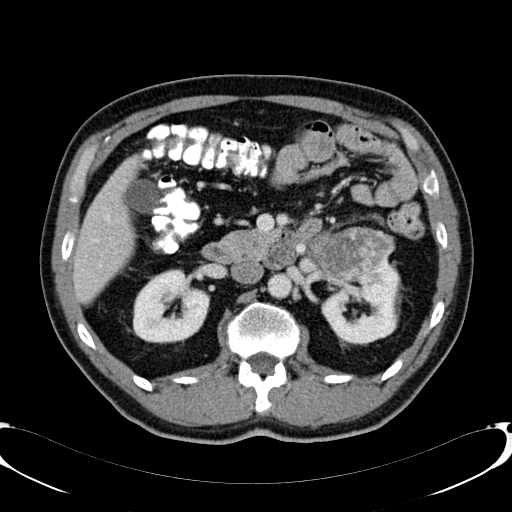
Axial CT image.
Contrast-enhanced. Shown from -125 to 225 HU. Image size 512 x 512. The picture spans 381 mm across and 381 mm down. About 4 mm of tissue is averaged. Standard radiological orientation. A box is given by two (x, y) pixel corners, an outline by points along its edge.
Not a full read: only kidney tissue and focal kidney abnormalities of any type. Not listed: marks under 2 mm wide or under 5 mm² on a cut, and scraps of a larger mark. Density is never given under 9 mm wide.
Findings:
The right renal parenchyma is at (132, 268)-(212, 345). Left kidney tissue: outline (387, 263) (389, 268) (391, 268) (398, 274) (399, 278) (398, 290) (396, 291) (395, 295) (395, 331) (382, 339) (373, 341) (372, 343) (348, 343) (347, 341) (337, 336) (331, 326) (329, 325) (323, 313) (324, 302) (333, 294) (337, 294) (339, 292) (348, 292) (350, 294) (350, 300) (348, 300) (348, 302) (344, 306) (344, 316) (350, 321) (356, 321) (363, 316) (370, 316) (374, 312) (374, 308) (364, 298) (364, 288) (360, 280) (376, 272).
The left kidney has a focal abnormality of 66 mm, anterior part, outline (349, 228) (369, 228) (385, 232) (393, 236) (395, 240) (395, 249) (388, 257) (387, 263) (380, 270) (369, 277) (360, 281) (345, 280) (342, 282) (327, 276) (319, 266) (308, 257) (307, 246) (314, 236) (324, 230) (330, 230) (334, 233) (338, 233) (343, 232); average density 70 HU, hypodense to the adjacent parenchyma (135 HU).
No focal abnormality is recorded in the right kidney on this cut.